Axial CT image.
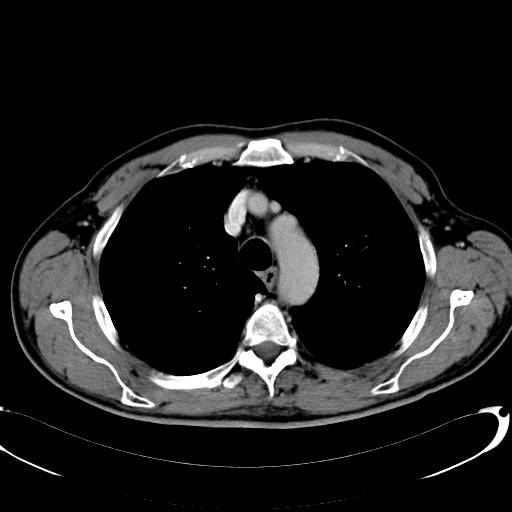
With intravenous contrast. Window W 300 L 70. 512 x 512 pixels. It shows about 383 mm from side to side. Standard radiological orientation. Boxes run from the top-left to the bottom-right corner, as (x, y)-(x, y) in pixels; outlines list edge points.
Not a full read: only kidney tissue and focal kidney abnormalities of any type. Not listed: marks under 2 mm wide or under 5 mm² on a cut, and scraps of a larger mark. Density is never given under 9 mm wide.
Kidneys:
The slice lies above the level of the kidneys, by roughly 24 cm; no kidney tissue is cut.